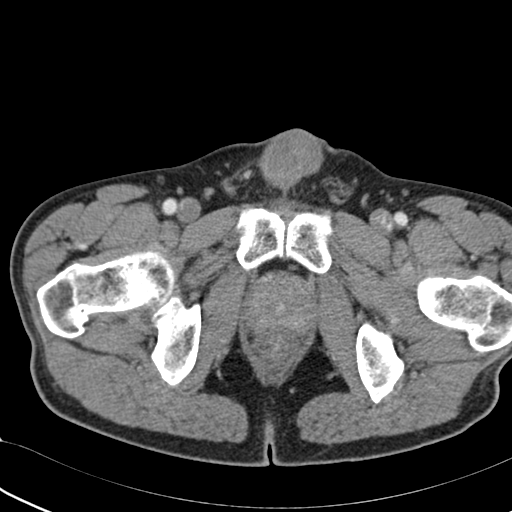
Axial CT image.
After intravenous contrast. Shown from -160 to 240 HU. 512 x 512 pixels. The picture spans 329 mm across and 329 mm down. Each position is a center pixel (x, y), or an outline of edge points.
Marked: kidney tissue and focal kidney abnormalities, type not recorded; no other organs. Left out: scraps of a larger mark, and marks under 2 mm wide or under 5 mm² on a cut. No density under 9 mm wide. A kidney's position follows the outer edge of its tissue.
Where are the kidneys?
This slice is roughly 21 cm below the level of the kidney and shows no kidney.
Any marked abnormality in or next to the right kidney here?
No.
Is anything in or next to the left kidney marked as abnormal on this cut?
No.